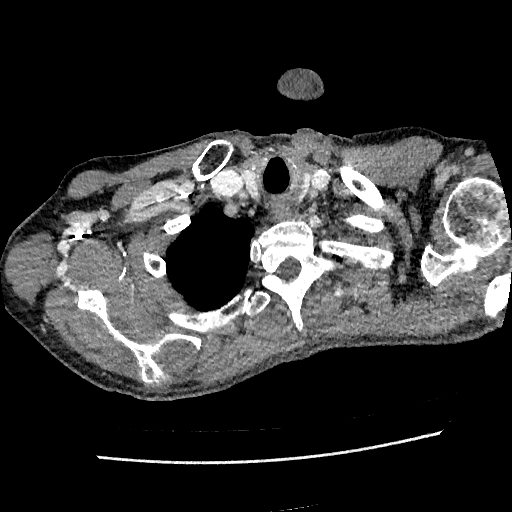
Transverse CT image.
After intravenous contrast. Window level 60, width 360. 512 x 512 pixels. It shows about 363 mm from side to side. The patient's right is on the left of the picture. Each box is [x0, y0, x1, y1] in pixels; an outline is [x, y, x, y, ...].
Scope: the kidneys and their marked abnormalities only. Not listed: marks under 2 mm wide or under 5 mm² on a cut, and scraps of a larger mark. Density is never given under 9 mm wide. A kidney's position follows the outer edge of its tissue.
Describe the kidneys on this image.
The slice lies above the level of the kidneys, by about 21 cm; no kidney tissue is cut.